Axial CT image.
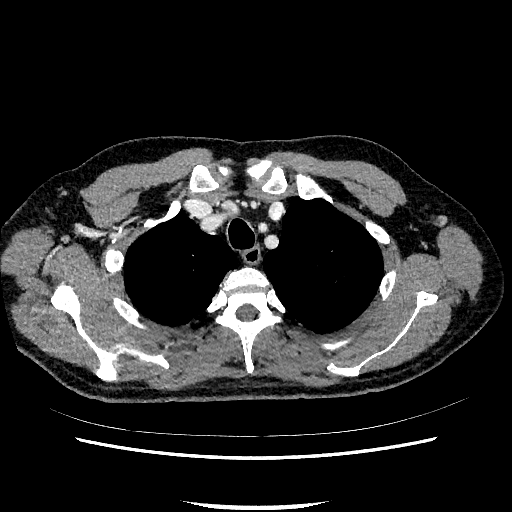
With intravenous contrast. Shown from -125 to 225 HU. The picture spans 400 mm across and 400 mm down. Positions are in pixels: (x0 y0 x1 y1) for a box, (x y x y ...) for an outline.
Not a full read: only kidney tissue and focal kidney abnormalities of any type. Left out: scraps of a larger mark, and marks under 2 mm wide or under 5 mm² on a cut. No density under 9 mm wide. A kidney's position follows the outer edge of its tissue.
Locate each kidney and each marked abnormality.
The slice lies above the level of the kidneys, by roughly 23 cm; no kidney tissue is cut.